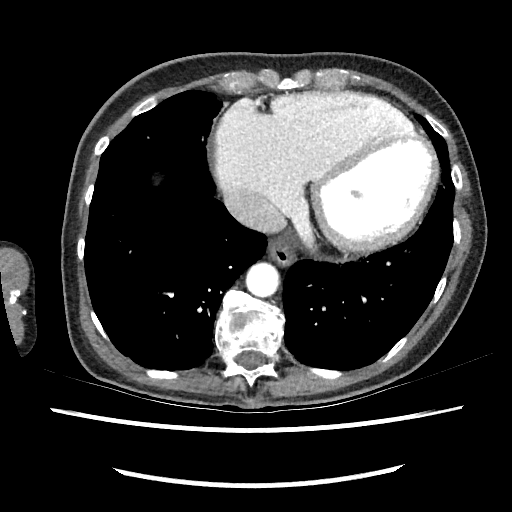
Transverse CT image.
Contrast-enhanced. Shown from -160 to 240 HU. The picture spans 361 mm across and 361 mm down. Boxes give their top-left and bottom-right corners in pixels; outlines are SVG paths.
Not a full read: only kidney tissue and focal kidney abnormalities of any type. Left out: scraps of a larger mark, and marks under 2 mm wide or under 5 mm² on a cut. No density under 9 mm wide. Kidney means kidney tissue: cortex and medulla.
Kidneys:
The slice lies above the level of the kidneys, by less than 3 cm; no kidney tissue is cut.